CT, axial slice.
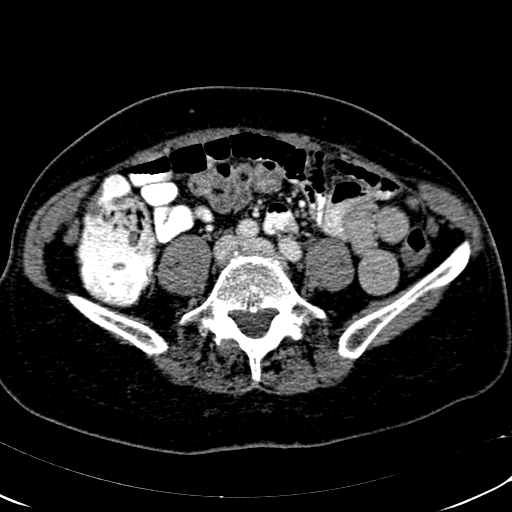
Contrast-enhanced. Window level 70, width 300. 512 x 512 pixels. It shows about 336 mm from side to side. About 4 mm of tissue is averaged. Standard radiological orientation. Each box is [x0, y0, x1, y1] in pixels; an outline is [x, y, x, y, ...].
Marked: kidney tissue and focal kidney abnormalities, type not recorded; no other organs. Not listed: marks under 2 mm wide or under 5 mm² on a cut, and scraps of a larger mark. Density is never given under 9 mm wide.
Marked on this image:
The slice lies below the level of the kidneys, by about 3 cm; no kidney tissue is cut.